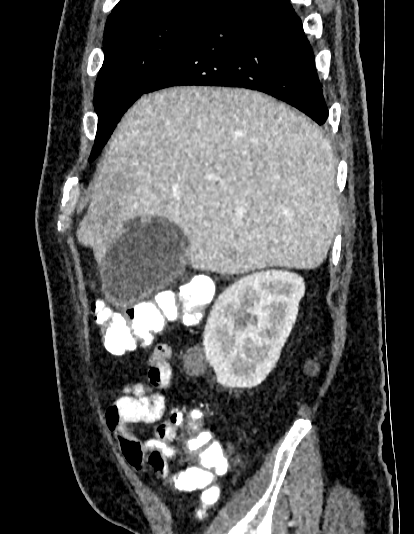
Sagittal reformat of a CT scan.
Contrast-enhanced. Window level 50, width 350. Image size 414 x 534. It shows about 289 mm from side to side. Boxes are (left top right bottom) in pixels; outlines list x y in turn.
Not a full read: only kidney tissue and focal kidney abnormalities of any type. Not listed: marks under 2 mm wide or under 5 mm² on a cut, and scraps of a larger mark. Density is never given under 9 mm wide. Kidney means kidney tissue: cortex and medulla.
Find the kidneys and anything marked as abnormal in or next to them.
Right kidney tissue: outline (265 270 284 270 296 273 304 279 305 292 302 297 301 304 299 306 295 326 292 329 289 338 282 348 278 363 259 385 253 387 245 387 241 390 230 390 219 384 216 379 215 371 210 367 210 362 206 357 205 349 203 347 203 335 205 333 207 319 219 295 225 289 243 277 255 272 261 272).
[{"finding": "lesion", "kidney": "right", "site": "anterior lower third", "size": "22 x 19 mm", "density": "mean about 45 HU, lower than the kidney tissue beside it (about 170 HU)", "location": "outline (195 346 205 348 206 356 210 361 210 365 206 368 205 372 198 377 188 376 186 370 184 368 184 355 190 348)"},
{"finding": "lesion", "kidney": "right", "notes": "smaller than 5 mm in this plane", "location": "(252 315 258 323)"}]